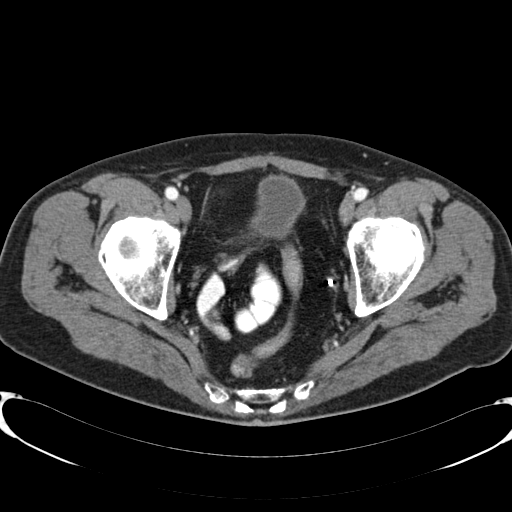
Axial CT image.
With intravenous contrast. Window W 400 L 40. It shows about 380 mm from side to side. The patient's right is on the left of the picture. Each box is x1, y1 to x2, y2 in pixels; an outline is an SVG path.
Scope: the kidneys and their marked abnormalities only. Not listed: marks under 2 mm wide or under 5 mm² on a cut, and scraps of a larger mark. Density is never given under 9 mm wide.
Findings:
This slice is about 17 cm below the level of the kidneys and shows no kidney.